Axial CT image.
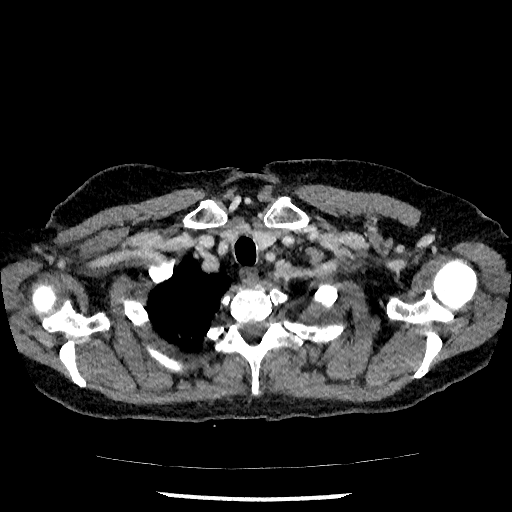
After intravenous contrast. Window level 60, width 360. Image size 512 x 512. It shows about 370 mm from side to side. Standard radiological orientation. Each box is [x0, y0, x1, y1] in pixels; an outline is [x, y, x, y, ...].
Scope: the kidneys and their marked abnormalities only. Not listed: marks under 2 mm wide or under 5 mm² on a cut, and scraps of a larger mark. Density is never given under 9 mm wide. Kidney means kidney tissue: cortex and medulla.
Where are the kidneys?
The slice lies above the level of the kidneys, by roughly 26 cm; no kidney tissue is cut.
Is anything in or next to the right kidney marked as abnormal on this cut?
No.
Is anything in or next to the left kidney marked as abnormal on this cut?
No.